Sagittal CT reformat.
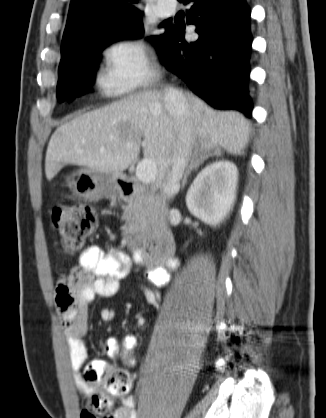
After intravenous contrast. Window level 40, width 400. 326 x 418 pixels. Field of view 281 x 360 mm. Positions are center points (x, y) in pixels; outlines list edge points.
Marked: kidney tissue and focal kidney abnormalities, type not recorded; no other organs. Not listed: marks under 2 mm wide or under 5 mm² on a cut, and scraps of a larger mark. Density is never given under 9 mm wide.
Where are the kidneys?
Right kidney tissue: outline (216, 160) (229, 160) (235, 164) (238, 172) (238, 179) (236, 197) (230, 212) (221, 223) (217, 225) (211, 225) (204, 223) (189, 212) (186, 204) (186, 195) (188, 194) (190, 186) (198, 174) (205, 167) (212, 164).
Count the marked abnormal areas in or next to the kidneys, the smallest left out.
None.
No abnormality is recorded in the right kidney on this cut.